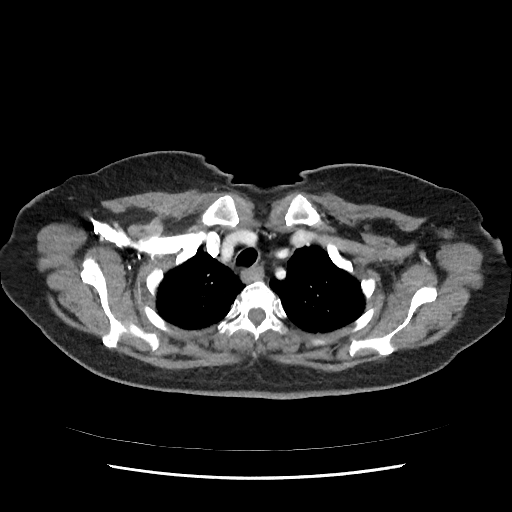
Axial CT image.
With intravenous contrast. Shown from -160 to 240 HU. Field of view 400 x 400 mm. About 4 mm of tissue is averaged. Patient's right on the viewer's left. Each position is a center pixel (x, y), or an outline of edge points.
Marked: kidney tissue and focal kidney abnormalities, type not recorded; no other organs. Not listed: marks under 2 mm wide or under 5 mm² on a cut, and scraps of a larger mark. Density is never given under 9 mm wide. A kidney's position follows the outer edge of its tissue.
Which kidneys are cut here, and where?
No kidney is on this slice, which lies roughly 19 cm above the level of the kidneys.
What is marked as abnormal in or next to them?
None.